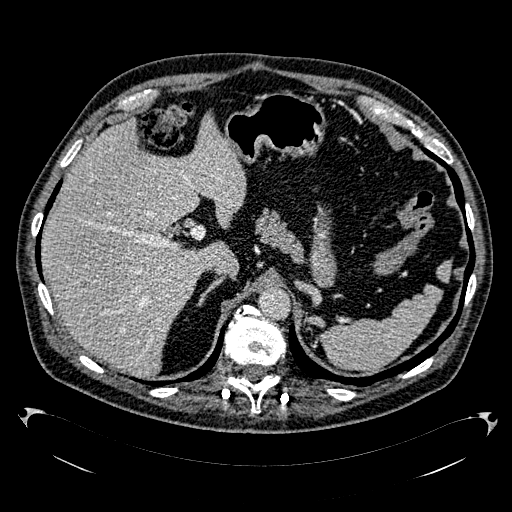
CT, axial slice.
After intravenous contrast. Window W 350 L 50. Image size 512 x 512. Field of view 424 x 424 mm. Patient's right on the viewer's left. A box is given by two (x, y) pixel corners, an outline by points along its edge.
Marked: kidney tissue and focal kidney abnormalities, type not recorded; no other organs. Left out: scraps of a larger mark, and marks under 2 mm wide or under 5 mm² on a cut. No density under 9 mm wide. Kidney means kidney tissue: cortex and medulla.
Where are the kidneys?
No kidney is on this slice, which lies less than 3 cm above the level of the kidney.
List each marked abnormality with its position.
None.